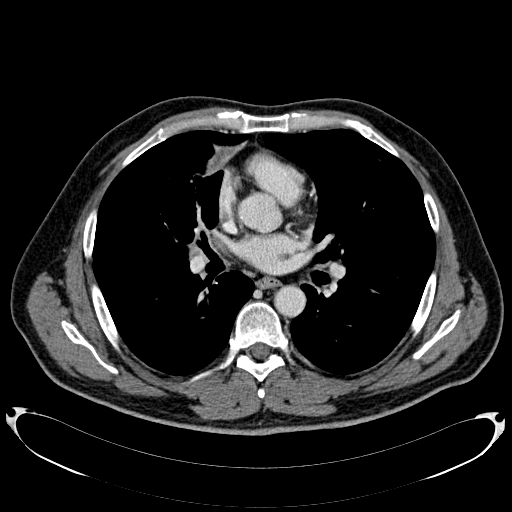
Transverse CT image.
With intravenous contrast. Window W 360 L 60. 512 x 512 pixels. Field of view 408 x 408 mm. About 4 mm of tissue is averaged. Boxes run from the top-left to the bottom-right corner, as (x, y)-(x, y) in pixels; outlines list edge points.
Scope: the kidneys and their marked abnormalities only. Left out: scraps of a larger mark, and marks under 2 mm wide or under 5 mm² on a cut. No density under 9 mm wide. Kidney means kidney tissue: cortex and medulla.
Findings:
The slice lies above the level of the kidneys, by about 16 cm; no kidney tissue is cut.